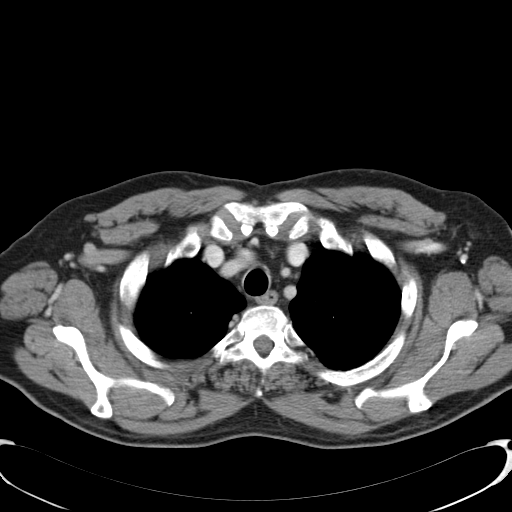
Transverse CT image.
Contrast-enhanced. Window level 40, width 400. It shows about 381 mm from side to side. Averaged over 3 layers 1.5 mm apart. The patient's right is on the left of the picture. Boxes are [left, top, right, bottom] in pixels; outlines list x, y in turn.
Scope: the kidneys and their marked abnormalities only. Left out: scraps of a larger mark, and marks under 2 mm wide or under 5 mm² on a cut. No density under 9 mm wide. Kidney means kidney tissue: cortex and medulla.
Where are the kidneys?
The slice lies above the level of the kidneys, by about 26 cm; no kidney tissue is cut.
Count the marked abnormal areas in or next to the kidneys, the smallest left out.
None.